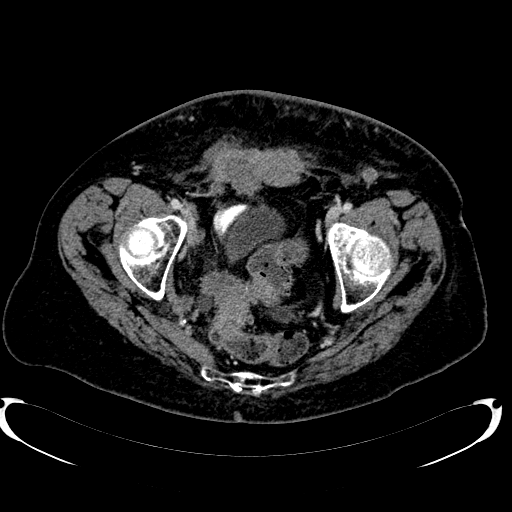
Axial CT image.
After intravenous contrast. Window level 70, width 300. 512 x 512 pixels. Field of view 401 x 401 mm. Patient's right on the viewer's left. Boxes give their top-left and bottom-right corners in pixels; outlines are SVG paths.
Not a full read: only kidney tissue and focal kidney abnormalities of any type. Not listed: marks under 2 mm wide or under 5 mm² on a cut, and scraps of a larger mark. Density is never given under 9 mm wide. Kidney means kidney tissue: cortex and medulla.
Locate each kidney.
No kidney is on this slice, which lies roughly 12 cm below the level of the kidneys.
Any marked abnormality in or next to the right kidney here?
No.
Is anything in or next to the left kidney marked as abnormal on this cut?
No.